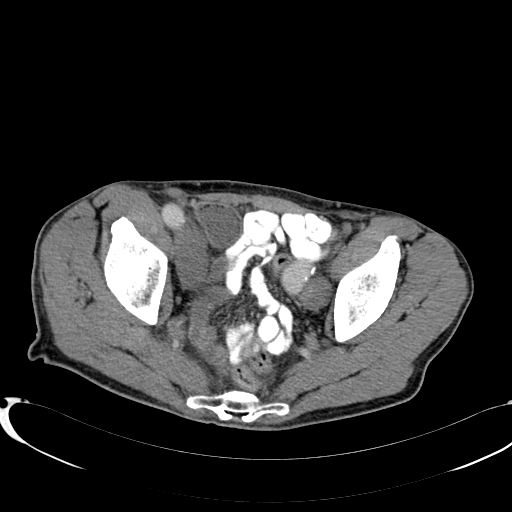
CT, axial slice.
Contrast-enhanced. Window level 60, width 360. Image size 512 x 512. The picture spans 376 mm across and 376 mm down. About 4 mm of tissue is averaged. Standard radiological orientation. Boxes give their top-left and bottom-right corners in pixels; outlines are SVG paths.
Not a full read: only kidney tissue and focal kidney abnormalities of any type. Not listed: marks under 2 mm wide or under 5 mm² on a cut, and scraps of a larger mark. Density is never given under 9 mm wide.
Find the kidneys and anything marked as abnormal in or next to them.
The slice lies below the level of the kidneys, by about 15 cm; no kidney tissue is cut.